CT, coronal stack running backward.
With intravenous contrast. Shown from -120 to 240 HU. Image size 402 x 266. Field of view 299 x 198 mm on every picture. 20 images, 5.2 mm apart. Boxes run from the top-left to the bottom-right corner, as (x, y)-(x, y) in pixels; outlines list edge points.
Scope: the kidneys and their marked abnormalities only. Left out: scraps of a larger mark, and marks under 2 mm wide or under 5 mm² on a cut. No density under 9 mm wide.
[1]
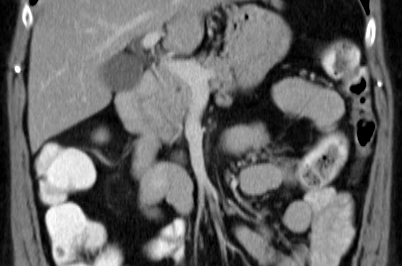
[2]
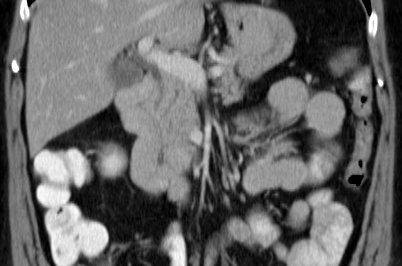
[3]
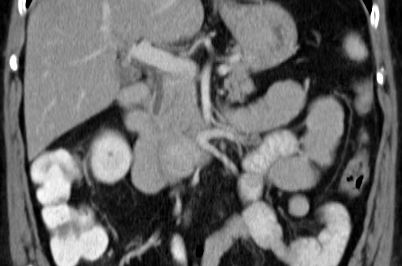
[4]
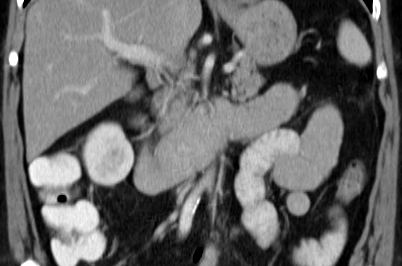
Right kidney: first seen on image 2. Image 3: right kidney (89, 130)-(132, 186).
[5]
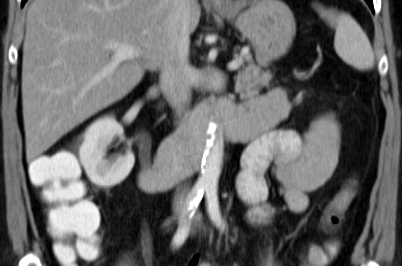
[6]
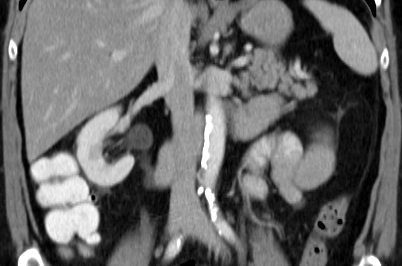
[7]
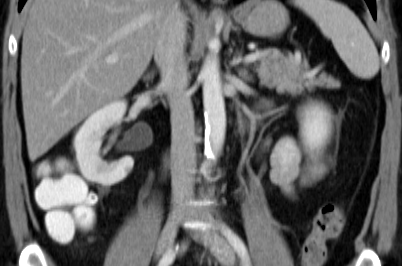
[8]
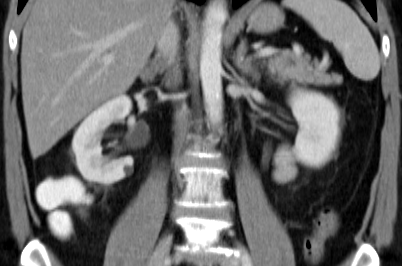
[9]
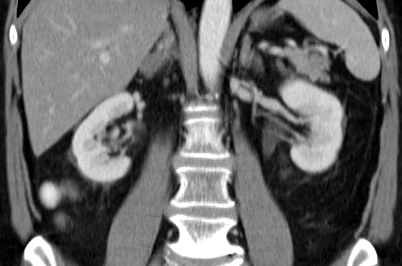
The left kidney comes into view on image 7. Image 5: right kidney (78, 115)-(137, 191). Abnormality of the right kidney, 9 x 8 mm, on images 7 to 8, widest on image 8 at (122, 164)-(135, 178).
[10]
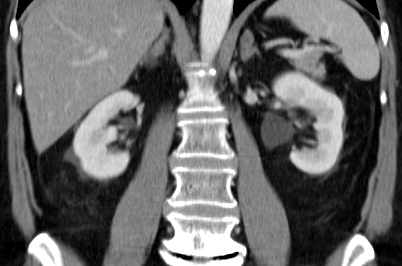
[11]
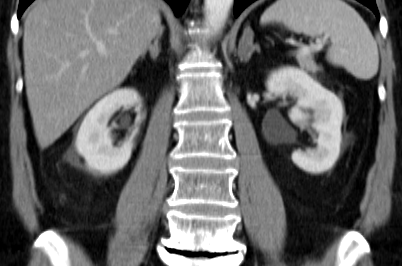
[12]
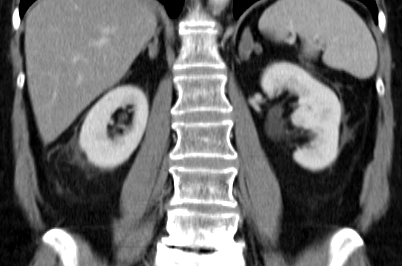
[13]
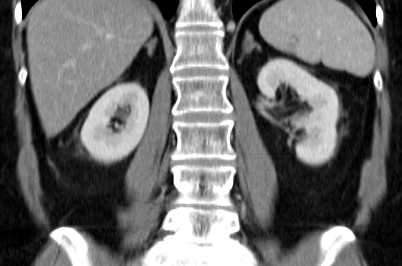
On image 13, right kidney (79, 79)-(152, 165) and left kidney (256, 58)-(340, 167). No abnormality is marked on images 10 to 13.
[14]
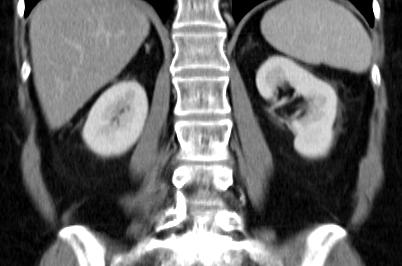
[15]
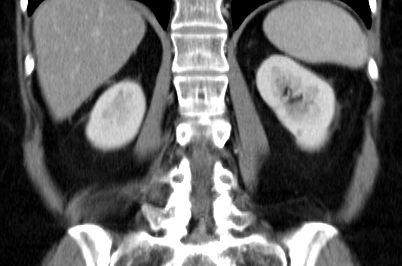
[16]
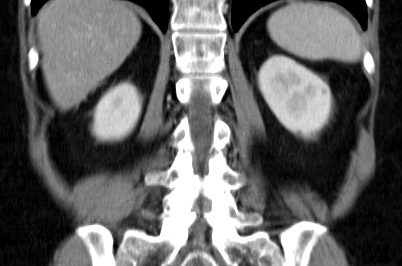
On image 14, right kidney (81, 75)-(150, 159) and left kidney (254, 54)-(339, 160). Abnormality of the left kidney, posteromedial interpolar region, 6 x 6 mm, seen on image 16, (296, 131)-(302, 137).
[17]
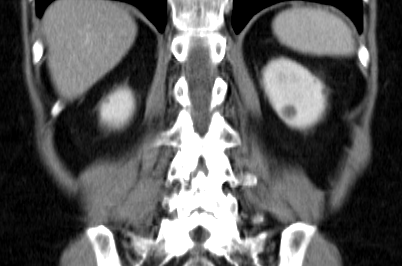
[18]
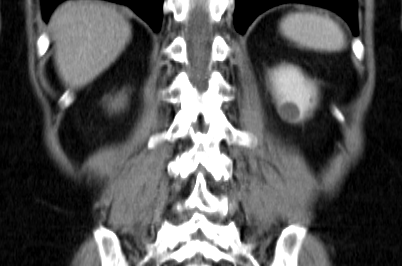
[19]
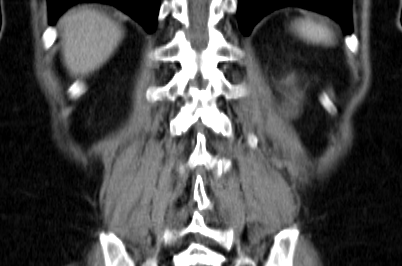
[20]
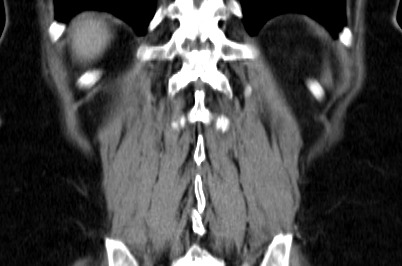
On image 19, left kidney (279, 78)-(304, 108). Abnormality of the left kidney, posterolateral part, at the junction of the interpolar region and upper pole, 5 x 5 mm, on image 17 at (322, 89)-(328, 95). The right kidney has an abnormality of 10 x 7 mm, seen from image 17 to 18; on image 18 it is at (100, 92)-(113, 105). 20 x 17 mm abnormality of the left kidney, posteromedial part, at the junction of the interpolar region and upper pole, on images 17 to 19, widest on image 18 at (275, 100)-(301, 124); about 20 HU inside, darker than the nearby kidney tissue (about 145 HU). Right kidney: last seen on image 17. The left kidney ends on image 19.
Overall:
The right kidney has about 120 mL of tissue and two marked abnormalities seen on these images.
The left kidney measures about 10 cm from pole to pole (tissue volume about 120 mL), with three marked abnormalities seen on these images.